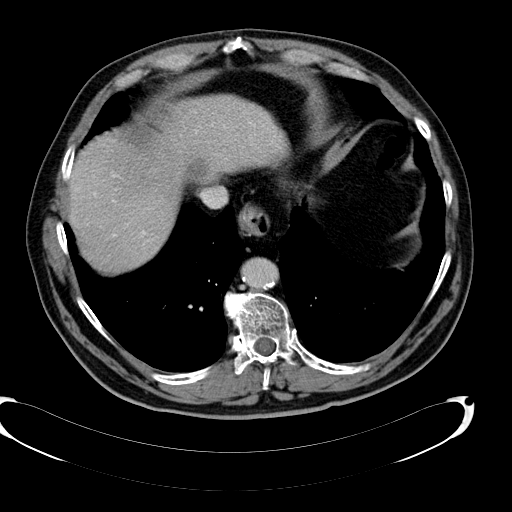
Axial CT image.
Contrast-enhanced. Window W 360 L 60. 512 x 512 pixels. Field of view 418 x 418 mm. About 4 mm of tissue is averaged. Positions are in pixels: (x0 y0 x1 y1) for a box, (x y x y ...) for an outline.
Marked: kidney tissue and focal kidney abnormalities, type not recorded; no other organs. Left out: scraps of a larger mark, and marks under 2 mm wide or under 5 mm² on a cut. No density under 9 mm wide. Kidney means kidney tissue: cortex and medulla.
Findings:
The slice lies above the level of the kidneys, by roughly 7 cm; no kidney tissue is cut.